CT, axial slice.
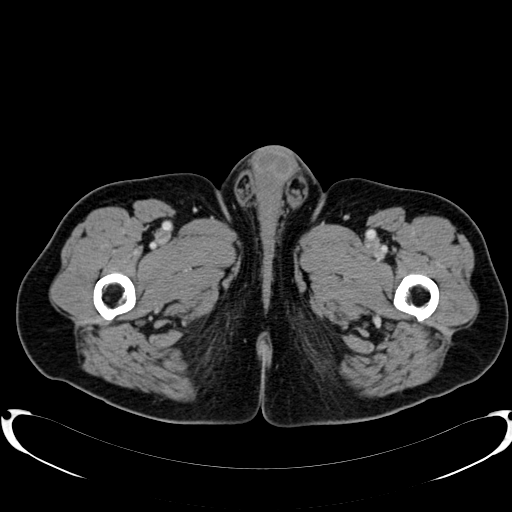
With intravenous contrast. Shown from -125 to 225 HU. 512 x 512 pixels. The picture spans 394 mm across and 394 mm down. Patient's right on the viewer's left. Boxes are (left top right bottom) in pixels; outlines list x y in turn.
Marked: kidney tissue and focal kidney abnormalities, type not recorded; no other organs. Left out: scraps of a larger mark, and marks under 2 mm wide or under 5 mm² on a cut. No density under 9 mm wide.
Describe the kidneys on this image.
No kidney is on this slice, which lies about 26 cm below the level of the kidneys.